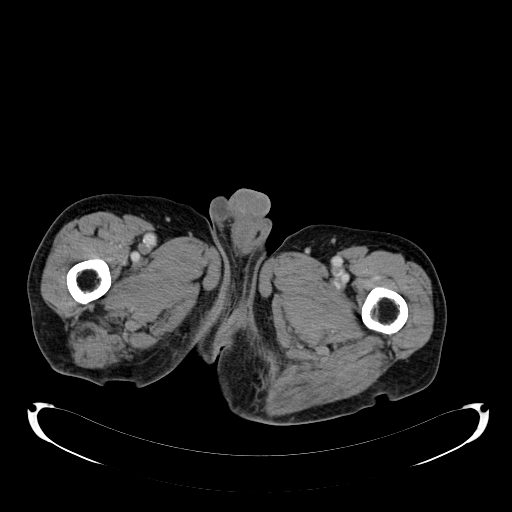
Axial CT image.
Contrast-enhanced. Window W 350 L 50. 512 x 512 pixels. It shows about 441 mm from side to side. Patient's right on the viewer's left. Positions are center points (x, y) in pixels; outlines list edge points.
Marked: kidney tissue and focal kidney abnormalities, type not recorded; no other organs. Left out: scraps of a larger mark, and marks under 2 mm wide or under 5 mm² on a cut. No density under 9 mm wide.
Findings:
The slice lies below the level of the kidneys, by roughly 22 cm; no kidney tissue is cut.